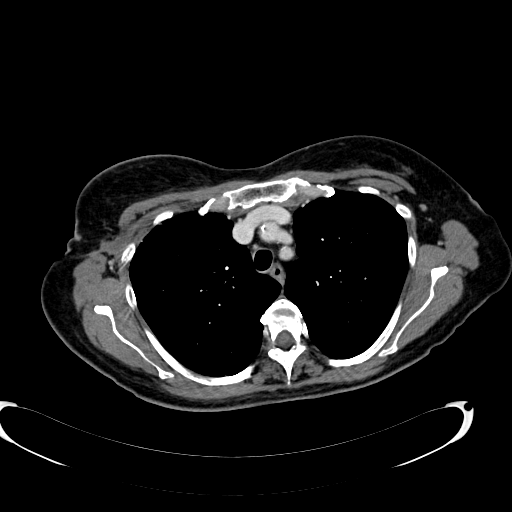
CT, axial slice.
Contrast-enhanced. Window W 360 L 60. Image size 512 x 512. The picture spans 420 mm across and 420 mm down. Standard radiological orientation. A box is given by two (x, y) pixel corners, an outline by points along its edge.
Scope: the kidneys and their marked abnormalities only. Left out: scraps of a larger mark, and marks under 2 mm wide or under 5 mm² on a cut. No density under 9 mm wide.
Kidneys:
No kidney is on this slice, which lies roughly 19 cm above the level of the kidneys.